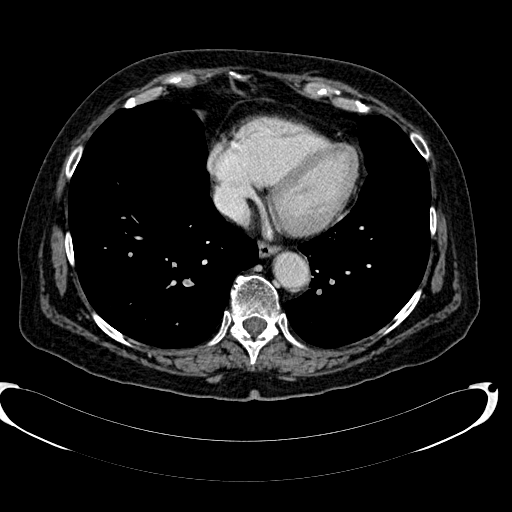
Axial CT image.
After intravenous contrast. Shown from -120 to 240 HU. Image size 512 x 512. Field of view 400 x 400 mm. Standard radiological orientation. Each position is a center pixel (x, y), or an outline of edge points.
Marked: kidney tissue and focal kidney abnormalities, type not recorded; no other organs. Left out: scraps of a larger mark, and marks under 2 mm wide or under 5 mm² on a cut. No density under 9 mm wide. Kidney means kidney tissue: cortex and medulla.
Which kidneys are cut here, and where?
This slice is roughly 9 cm above the level of the kidneys and shows no kidney.
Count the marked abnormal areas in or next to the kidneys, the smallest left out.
None.